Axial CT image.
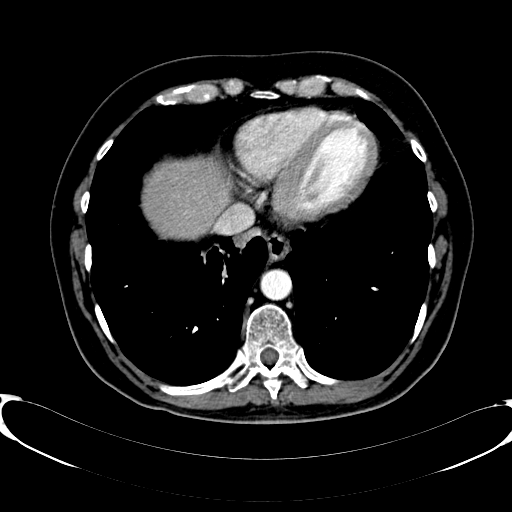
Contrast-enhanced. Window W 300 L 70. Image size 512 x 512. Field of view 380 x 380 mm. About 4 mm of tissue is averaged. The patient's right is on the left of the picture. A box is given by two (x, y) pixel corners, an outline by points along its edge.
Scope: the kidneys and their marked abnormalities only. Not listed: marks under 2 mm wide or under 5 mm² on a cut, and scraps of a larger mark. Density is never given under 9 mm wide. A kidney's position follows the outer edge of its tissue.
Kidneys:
The slice lies above the level of the kidneys, by roughly 8 cm; no kidney tissue is cut.